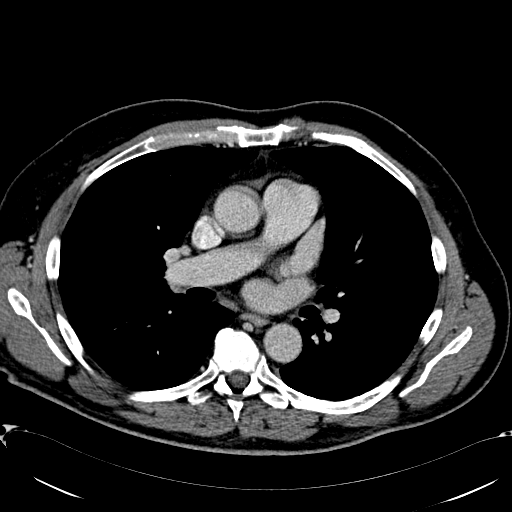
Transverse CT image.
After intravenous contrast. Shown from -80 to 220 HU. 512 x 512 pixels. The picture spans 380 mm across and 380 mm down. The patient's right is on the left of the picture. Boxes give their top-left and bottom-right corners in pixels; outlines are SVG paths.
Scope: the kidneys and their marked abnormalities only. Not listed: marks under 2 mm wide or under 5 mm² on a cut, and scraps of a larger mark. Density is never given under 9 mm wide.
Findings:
The slice lies above the level of the kidney, by about 16 cm; no kidney tissue is cut.